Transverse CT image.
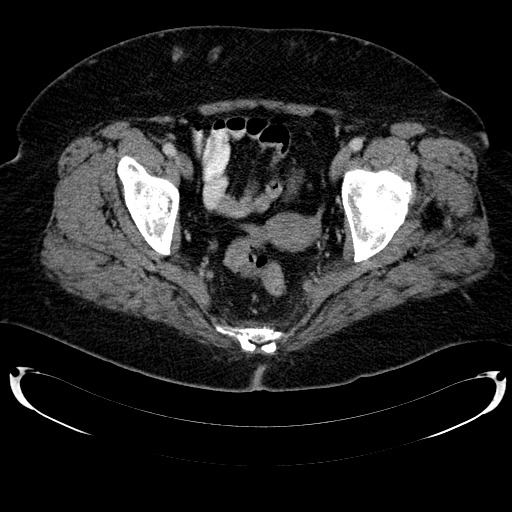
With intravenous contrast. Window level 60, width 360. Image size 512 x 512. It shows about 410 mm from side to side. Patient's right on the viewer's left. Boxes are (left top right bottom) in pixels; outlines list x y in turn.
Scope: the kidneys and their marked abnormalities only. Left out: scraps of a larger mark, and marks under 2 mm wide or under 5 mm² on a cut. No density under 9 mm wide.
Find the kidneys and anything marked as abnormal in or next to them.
This slice is about 12 cm below the level of the kidney and shows no kidney.